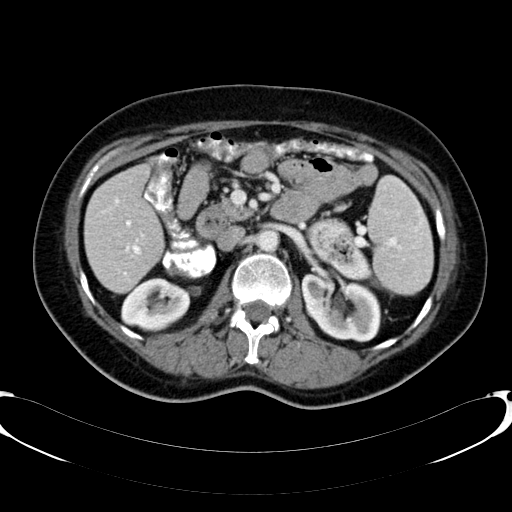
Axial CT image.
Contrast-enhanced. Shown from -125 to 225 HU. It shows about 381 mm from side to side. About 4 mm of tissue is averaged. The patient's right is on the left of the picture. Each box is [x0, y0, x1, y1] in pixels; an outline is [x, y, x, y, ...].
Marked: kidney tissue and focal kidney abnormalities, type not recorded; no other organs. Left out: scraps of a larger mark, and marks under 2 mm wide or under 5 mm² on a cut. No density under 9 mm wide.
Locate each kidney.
The right renal parenchyma is at [120, 277, 192, 332], cut through its lower third. The left renal parenchyma is at [301, 273, 383, 344].
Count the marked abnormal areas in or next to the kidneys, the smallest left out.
None.
No focal abnormality is recorded in either kidney on this cut.